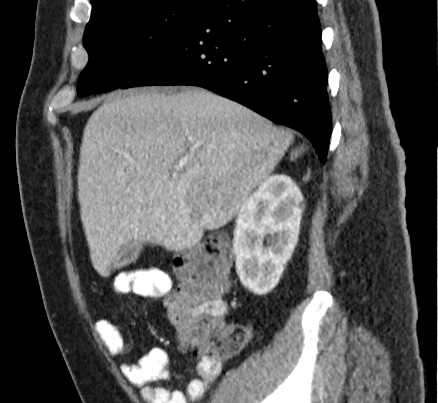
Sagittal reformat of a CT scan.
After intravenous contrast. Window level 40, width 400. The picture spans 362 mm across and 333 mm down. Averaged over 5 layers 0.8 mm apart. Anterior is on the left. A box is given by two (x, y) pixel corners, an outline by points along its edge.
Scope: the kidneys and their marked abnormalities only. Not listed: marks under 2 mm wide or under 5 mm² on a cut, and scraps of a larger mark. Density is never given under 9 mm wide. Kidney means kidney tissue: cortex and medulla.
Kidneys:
Right kidney tissue: outline (274, 175) (283, 175) (292, 179) (304, 196) (304, 200) (301, 201) (298, 205) (301, 208) (303, 208) (299, 239) (295, 244) (295, 247) (276, 286) (271, 291) (265, 294) (256, 295) (248, 290) (242, 284) (236, 269) (236, 255) (233, 246) (235, 219) (245, 201) (267, 178).
6 x 5 mm abnormality of the right kidney, posterior part, at (297, 200)-(305, 209).